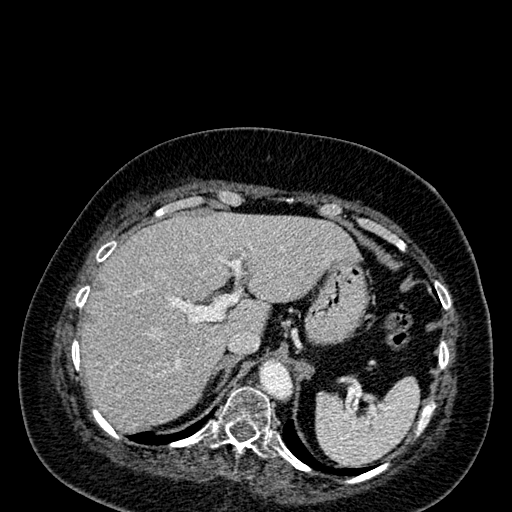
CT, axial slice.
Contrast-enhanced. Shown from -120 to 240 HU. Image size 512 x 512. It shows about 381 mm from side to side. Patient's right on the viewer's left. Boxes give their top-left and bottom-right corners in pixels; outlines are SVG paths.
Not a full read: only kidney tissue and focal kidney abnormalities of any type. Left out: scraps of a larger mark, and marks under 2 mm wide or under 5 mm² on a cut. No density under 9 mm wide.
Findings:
This slice is less than 3 cm above the level of the kidneys and shows no kidney.